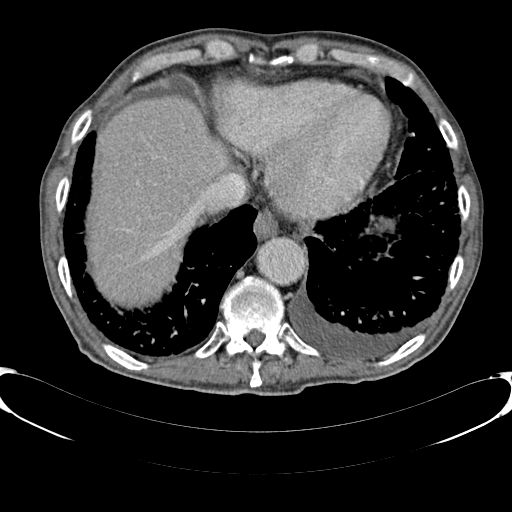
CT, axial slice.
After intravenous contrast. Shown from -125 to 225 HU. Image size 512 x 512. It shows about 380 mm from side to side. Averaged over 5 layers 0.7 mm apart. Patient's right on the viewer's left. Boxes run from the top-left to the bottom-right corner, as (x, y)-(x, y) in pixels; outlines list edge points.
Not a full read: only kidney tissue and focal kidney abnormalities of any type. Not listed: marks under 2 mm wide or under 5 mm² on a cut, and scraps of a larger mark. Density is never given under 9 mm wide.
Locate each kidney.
No kidney is on this slice, which lies roughly 3 cm above the level of the kidneys.
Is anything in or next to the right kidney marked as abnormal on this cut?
No.
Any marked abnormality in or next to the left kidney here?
No.